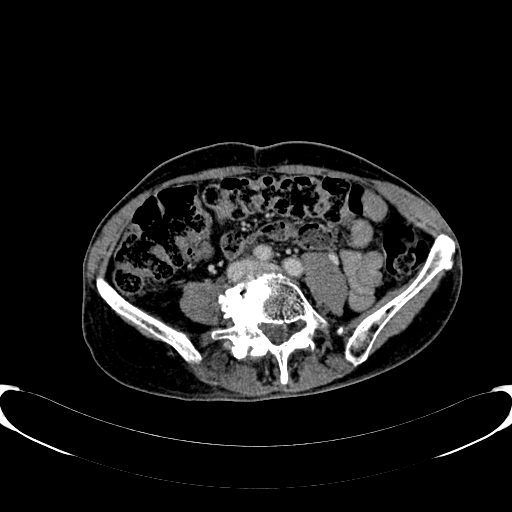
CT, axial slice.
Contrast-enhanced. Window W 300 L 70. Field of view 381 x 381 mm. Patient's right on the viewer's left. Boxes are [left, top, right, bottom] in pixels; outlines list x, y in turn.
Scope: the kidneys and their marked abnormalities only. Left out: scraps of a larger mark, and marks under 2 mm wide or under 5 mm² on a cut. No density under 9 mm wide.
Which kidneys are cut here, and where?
This slice is less than 3 cm below the level of the kidneys and shows no kidney.
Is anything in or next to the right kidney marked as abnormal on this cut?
No.
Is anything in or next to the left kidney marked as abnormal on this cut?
No.